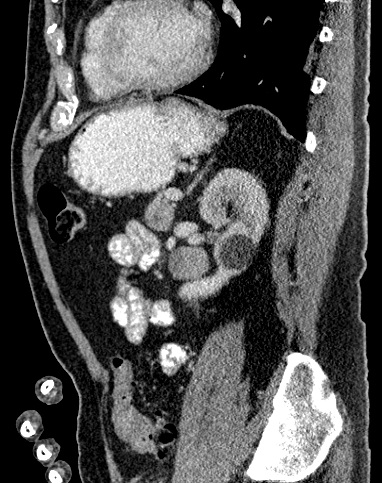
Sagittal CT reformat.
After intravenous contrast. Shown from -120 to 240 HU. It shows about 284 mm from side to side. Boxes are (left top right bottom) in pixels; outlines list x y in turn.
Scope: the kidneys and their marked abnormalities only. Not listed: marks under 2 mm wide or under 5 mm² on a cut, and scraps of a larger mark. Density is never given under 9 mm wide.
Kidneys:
Left kidney tissue: outline (225 170 240 170 253 175 257 179 268 200 268 221 265 226 264 232 261 236 258 249 249 238 242 235 233 235 224 239 219 251 219 262 227 269 235 271 244 269 242 273 230 278 220 289 216 290 213 294 209 294 206 297 199 299 184 299 180 292 184 286 192 282 198 282 203 279 212 277 216 273 218 268 218 264 214 256 214 250 223 237 227 228 225 226 218 224 209 224 201 218 199 210 201 205 201 199 211 181 217 174).
[{"finding": "lesion", "kidney": "left", "site": "interpolar region", "size": "2.9 x 2.6 cm", "density": "attenuation near -15 HU, hypodense to the adjacent parenchyma (105 HU)", "location": "(217 234 257 272)"}]